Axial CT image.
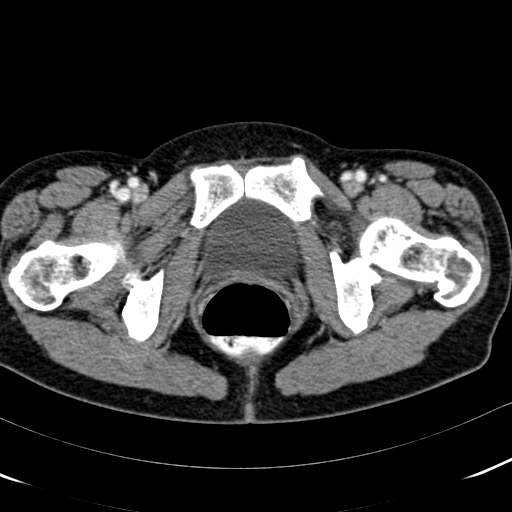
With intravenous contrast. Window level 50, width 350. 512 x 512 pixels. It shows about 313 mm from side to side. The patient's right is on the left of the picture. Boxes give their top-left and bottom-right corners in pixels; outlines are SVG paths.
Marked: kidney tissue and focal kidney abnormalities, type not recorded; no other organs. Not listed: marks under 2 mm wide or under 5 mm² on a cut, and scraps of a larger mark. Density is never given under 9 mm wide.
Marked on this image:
This slice is about 19 cm below the level of the kidneys and shows no kidney.